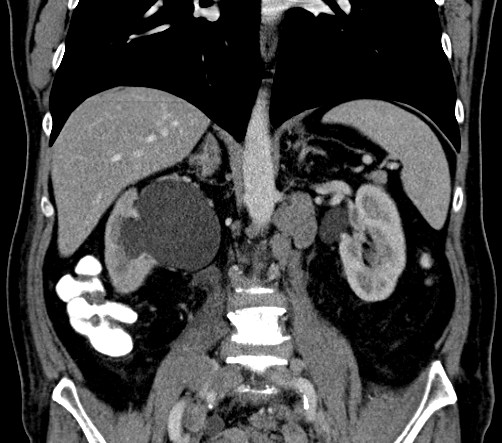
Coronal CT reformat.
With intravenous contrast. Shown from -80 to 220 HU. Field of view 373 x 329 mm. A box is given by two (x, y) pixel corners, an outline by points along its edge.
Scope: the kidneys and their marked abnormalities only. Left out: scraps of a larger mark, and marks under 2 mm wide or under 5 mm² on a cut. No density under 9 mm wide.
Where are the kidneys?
Right kidney tissue: (103, 187)-(156, 296). The left renal parenchyma is at (337, 182)-(408, 305).
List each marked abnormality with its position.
No focal abnormality is marked in either kidney on this image.